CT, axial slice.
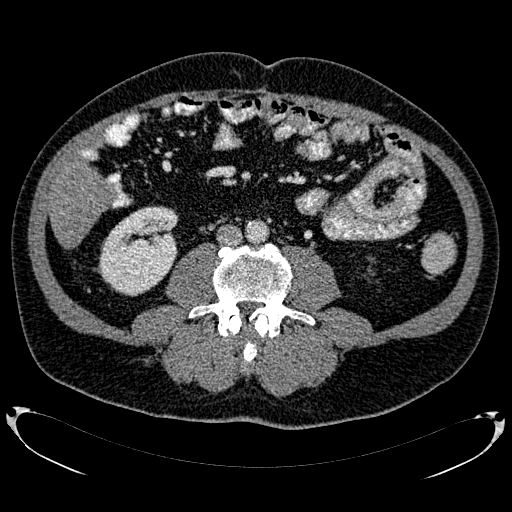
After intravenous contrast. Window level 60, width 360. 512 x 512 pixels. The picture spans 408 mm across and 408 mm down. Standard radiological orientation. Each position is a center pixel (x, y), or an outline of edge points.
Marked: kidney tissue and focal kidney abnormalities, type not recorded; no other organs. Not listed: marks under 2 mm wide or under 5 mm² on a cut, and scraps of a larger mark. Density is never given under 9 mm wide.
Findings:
Right kidney tissue: outline (146, 207) (163, 207) (167, 208) (168, 210) (172, 210) (176, 213) (177, 225) (172, 230) (163, 230) (162, 228) (159, 228) (157, 223) (150, 223) (143, 231) (133, 233) (129, 238) (127, 244) (128, 245) (129, 243) (137, 240) (146, 240) (148, 242) (148, 245) (152, 247) (156, 246) (159, 240) (164, 236) (172, 235) (174, 242) (176, 243) (176, 256) (174, 257) (172, 266) (169, 268) (167, 274) (156, 285) (151, 289) (143, 292) (142, 294) (128, 295) (124, 294) (123, 292) (120, 292) (110, 285) (107, 281) (106, 276) (106, 278) (103, 278) (101, 271) (103, 246) (109, 233) (115, 226) (118, 225) (125, 218) (130, 216) (132, 213) (142, 210), cut through its middle third. The left kidney ends at about this level.
No lesion is recorded in the right kidney on this cut.